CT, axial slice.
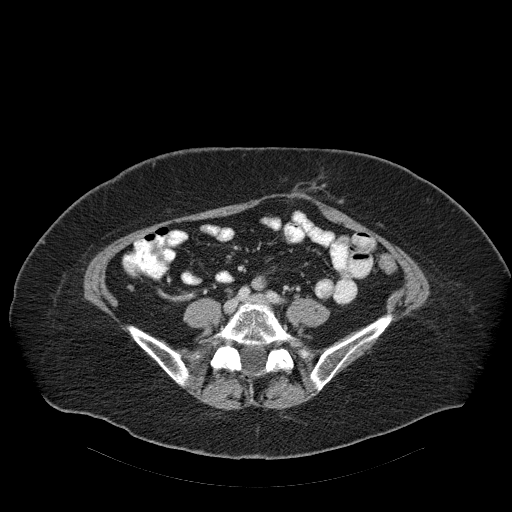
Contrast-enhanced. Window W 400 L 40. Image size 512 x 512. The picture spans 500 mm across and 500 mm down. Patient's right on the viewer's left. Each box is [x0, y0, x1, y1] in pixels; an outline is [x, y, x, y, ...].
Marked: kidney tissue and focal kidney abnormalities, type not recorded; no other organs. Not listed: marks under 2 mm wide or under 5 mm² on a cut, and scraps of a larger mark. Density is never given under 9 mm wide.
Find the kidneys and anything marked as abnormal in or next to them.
This slice is roughly 6 cm below the level of the kidneys and shows no kidney.